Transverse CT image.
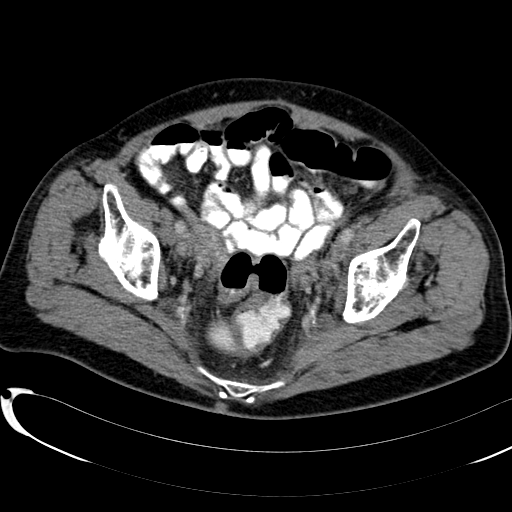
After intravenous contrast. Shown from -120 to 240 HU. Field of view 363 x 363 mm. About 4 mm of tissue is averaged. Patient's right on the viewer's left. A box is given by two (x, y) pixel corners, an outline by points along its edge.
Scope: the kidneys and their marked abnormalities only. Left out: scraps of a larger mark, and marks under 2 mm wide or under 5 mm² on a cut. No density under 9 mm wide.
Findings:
This slice is about 9 cm below the level of the kidneys and shows no kidney.